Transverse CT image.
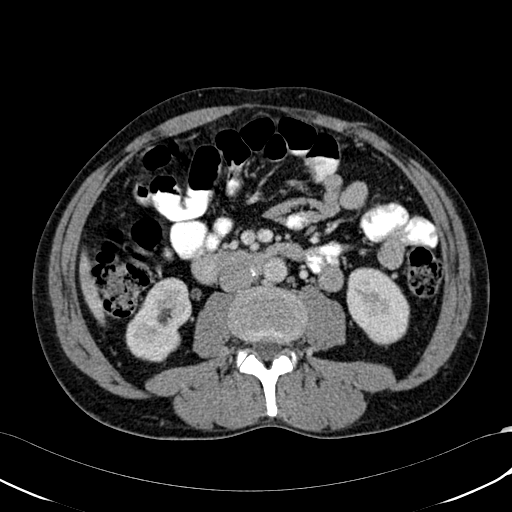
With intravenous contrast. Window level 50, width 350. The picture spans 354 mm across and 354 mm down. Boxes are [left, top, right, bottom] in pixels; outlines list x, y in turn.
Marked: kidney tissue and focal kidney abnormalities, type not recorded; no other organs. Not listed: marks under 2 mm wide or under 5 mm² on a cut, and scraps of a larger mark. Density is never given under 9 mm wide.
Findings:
Right kidney [124, 276, 194, 364], cut through its lower third. The left renal parenchyma is at [346, 267, 410, 345], at the level of its lower third.
No focal abnormality is marked in either kidney on this image.